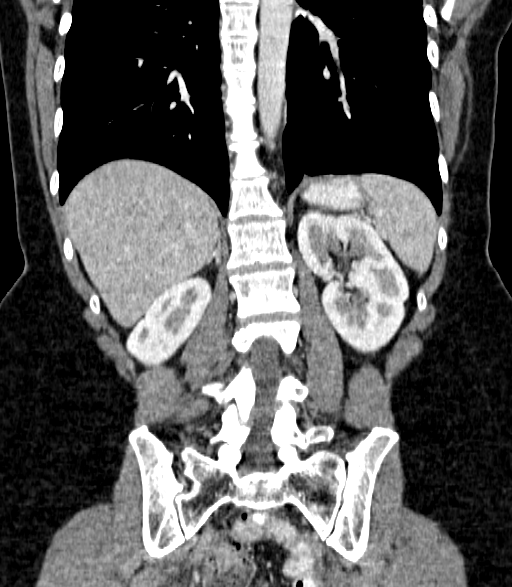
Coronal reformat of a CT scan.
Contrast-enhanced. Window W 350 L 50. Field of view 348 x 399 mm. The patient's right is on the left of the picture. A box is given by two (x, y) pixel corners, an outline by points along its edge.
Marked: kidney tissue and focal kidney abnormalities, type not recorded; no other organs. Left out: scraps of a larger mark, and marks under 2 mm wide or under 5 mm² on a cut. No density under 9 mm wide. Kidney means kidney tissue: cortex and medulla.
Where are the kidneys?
Right kidney tissue: outline (194, 276) (202, 276) (210, 284) (210, 300) (204, 310) (200, 322) (195, 328) (191, 337) (185, 340) (174, 352) (173, 355) (162, 364) (145, 364) (134, 355) (132, 355) (127, 348) (128, 336) (146, 315) (146, 313) (154, 302) (169, 287) (190, 280). Left kidney tissue: outline (309, 212) (318, 212) (322, 216) (333, 216) (335, 218) (353, 216) (364, 223) (369, 223) (369, 225) (379, 234) (382, 242) (400, 267) (409, 287) (409, 296) (405, 302) (404, 308) (405, 317) (400, 323) (393, 338) (385, 346) (374, 351) (360, 351) (342, 338) (337, 328) (330, 320) (323, 302) (323, 291) (325, 287) (332, 282) (340, 283) (342, 285) (342, 290) (345, 293) (347, 301) (352, 302) (353, 298) (359, 291) (359, 288) (354, 284) (356, 280) (352, 276) (349, 276) (349, 273) (352, 270) (352, 266) (361, 262) (363, 260) (357, 254) (351, 253) (351, 245) (349, 243) (340, 243) (337, 247) (329, 247) (326, 251) (333, 263) (333, 275) (322, 276) (312, 271) (306, 263) (298, 245) (298, 229) (300, 221).
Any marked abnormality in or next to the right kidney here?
No. The right kidney shows no marked focal abnormality here.
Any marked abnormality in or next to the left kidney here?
No. No focal abnormality is recorded in the left kidney on this cut.